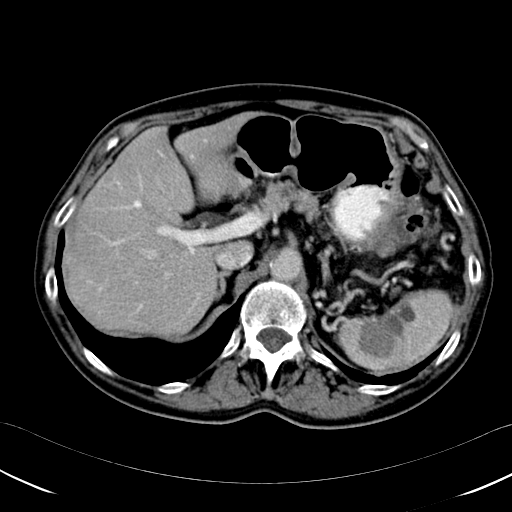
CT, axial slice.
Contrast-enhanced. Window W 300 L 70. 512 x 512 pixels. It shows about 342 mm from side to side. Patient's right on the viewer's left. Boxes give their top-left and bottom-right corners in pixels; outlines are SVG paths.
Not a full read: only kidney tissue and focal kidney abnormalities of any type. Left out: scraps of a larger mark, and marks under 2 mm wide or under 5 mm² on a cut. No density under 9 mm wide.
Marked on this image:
No kidney is on this slice, which lies less than 3 cm above the level of the kidneys.